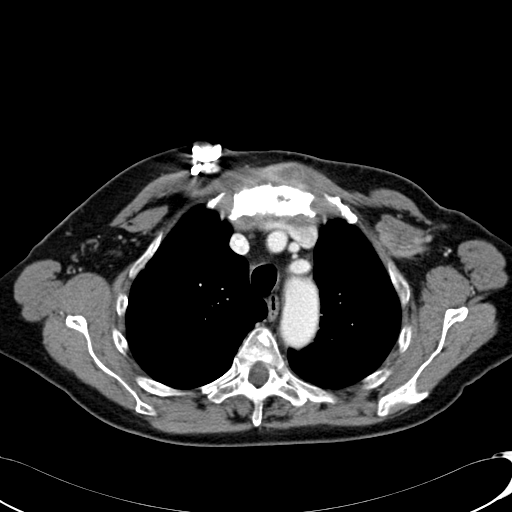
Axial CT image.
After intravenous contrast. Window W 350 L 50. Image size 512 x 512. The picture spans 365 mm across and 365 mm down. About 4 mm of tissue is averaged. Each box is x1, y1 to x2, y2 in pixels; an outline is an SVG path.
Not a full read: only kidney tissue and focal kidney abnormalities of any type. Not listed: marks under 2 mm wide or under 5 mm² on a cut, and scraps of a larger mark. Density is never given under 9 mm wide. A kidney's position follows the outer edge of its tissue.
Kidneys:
No kidney is on this slice, which lies about 18 cm above the level of the kidneys.